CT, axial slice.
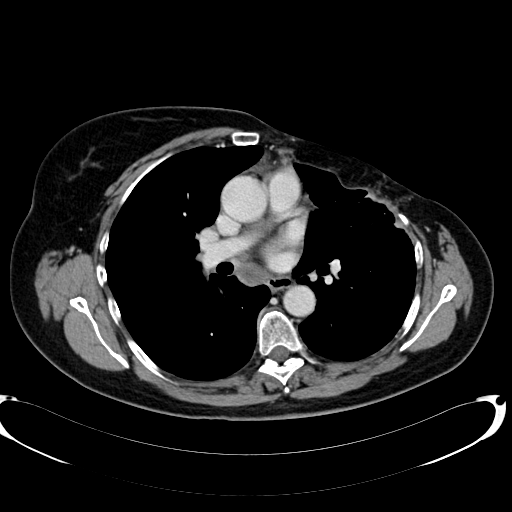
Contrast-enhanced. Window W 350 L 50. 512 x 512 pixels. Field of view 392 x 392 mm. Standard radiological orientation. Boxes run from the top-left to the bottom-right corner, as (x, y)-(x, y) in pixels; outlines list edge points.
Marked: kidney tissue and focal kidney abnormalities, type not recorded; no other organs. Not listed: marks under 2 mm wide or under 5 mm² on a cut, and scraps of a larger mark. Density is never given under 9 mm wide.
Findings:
This slice is about 15 cm above the level of the kidneys and shows no kidney.